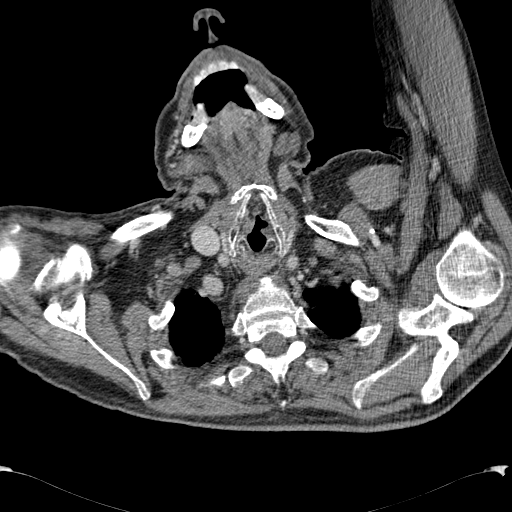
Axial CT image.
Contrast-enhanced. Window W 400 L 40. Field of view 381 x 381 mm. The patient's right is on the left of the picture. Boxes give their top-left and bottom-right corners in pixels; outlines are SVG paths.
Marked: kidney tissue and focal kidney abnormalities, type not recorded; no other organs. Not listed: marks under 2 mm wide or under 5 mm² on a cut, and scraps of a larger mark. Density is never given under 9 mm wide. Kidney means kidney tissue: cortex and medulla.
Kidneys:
The slice lies above the level of the kidneys, by about 25 cm; no kidney tissue is cut.